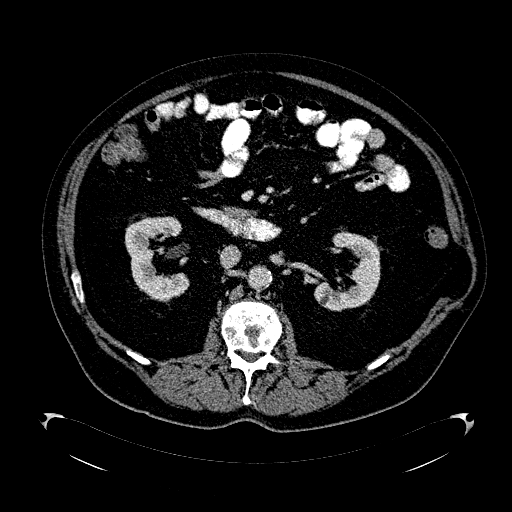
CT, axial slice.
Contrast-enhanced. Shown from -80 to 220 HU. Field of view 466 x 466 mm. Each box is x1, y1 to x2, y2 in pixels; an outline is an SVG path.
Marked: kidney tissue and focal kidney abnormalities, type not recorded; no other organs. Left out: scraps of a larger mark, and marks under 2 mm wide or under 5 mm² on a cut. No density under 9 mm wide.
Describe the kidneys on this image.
Right kidney tissue: outline M156 217H171L178 220L181 224L182 232L178 236H171L166 233H159L154 236H151L148 239V246L154 252V257L151 261V263L156 269L155 273L157 276H161L166 280H169L177 274H183L189 281V286L181 295L165 300L153 298L138 287L133 277L131 256L126 248L125 241L127 229L139 221Z. Left kidney tissue: outline M342 233L353 234L365 238L375 245L380 256V278L374 294L366 303L356 307L332 309L325 306L329 299L327 295L321 299V303L316 300V288L326 283L338 292L347 291L355 283L353 280V270L359 265V259L354 251L345 247H339L334 243L335 237Z.
10 by 6 mm abnormality of the left kidney, posteromedial part, at x1=319 y1=294 x2=330 y2=306.
No abnormality is recorded in the right kidney on this cut.